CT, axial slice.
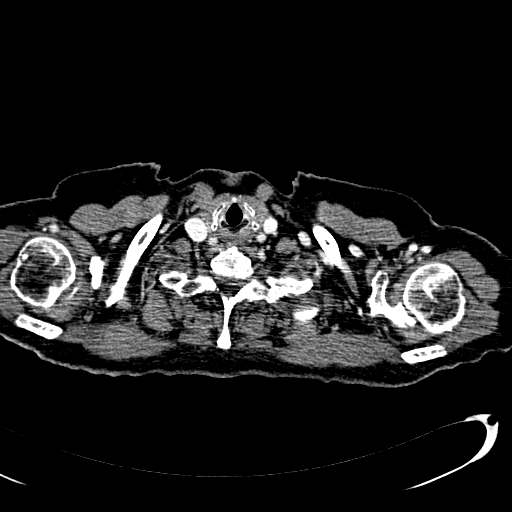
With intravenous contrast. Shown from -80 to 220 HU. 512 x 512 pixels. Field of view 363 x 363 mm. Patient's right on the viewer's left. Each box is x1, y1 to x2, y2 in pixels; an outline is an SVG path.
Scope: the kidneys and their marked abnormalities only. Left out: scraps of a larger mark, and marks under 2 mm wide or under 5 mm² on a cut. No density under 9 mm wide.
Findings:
This slice is about 27 cm above the level of the kidneys and shows no kidney.